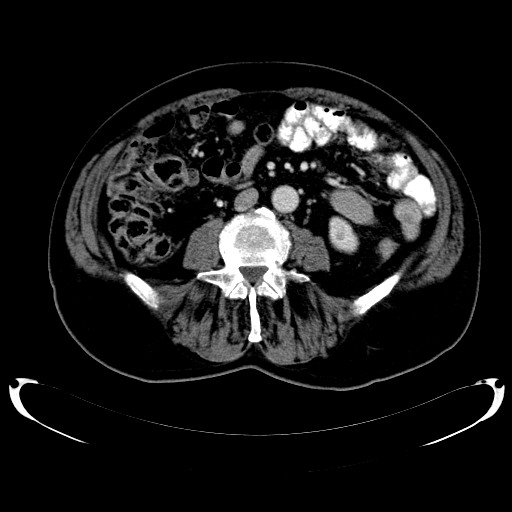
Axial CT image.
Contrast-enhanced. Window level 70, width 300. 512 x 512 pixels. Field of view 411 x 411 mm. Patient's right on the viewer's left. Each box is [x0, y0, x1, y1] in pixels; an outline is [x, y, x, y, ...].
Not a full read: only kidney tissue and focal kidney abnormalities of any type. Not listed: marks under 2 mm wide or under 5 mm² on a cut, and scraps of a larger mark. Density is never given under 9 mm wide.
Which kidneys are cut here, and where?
No right kidney on this image. Left kidney [327, 214, 360, 255], at the level of its lower third.
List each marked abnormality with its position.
The left kidney shows no marked abnormality here.